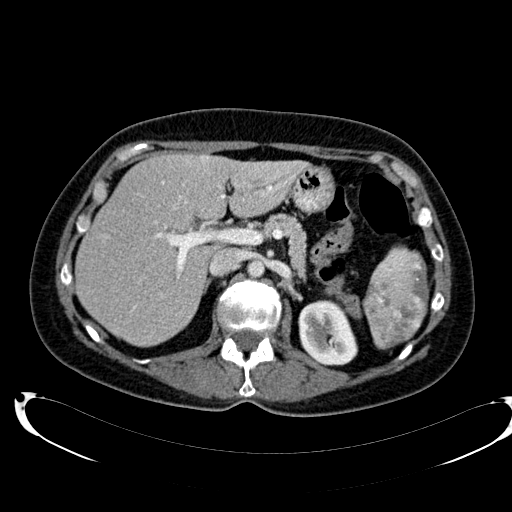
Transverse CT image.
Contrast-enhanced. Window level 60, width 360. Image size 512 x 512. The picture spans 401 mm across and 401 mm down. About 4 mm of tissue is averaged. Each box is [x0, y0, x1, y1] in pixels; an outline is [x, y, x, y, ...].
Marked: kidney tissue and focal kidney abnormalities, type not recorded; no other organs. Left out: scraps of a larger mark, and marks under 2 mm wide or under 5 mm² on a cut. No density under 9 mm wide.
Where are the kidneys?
The right kidney is not seen on this cut. Left kidney tissue: outline [320, 302, 336, 304, 340, 308, 354, 338, 354, 343, 356, 345, 356, 354, 350, 361, 348, 361, 344, 365, 325, 365, 320, 362, 317, 362, 319, 360, 310, 356, 301, 343, 299, 321, 302, 310, 314, 303], at the level of its upper pole.
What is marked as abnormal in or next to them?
No focal abnormality is marked in the left kidney on this image.